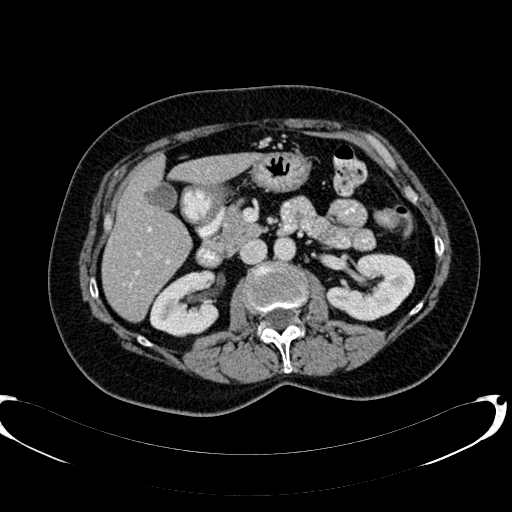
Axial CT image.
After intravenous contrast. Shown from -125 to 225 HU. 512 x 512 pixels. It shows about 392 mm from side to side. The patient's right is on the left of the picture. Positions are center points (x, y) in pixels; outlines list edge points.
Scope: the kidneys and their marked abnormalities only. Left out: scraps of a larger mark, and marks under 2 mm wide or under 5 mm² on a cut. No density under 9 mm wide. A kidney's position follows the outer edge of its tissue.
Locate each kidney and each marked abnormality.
Right kidney tissue: outline (202, 272) (209, 272) (213, 274) (214, 281) (212, 285) (209, 286) (209, 284) (207, 282) (205, 289) (201, 289) (199, 291) (196, 291) (195, 293) (186, 295) (180, 301) (180, 302) (185, 304) (188, 310) (196, 310) (201, 306) (201, 304) (209, 302) (216, 308) (217, 311) (218, 310) (218, 318) (216, 318) (213, 324) (204, 332) (192, 333) (188, 334) (187, 336) (172, 336) (165, 330) (159, 330) (155, 328) (150, 321) (150, 315) (155, 300) (158, 298) (158, 296) (168, 286) (177, 281) (179, 278) (186, 276) (189, 273); the slice crosses its interpolar region. Left kidney tissue: outline (368, 255) (393, 255) (401, 257) (410, 265) (411, 269) (413, 270) (415, 276) (415, 284) (410, 294) (406, 297) (404, 302) (396, 310) (389, 313) (388, 315) (380, 317) (379, 319) (373, 321) (362, 321) (355, 319) (348, 313) (332, 306) (328, 300) (328, 291) (332, 287) (349, 287) (350, 289) (358, 291) (359, 293) (364, 295) (369, 295) (373, 293) (376, 287) (379, 285) (379, 283) (384, 279) (384, 278) (380, 274) (374, 272) (359, 272) (358, 261) (362, 257); the slice crosses its interpolar region.
No abnormality is recorded in either kidney on this cut.